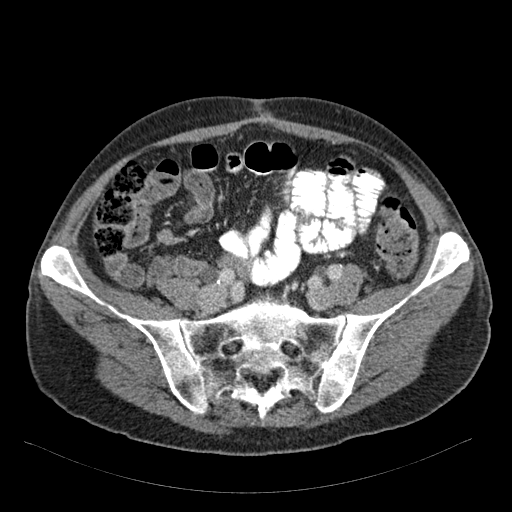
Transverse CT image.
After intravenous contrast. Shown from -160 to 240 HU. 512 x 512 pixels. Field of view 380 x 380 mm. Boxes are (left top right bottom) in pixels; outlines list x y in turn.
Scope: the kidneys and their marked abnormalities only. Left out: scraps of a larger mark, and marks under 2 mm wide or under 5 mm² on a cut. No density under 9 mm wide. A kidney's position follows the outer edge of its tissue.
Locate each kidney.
The slice lies below the level of the kidneys, by about 6 cm; no kidney tissue is cut.
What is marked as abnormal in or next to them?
None.